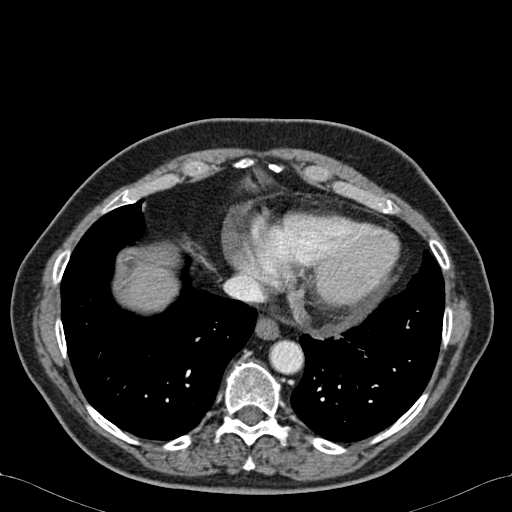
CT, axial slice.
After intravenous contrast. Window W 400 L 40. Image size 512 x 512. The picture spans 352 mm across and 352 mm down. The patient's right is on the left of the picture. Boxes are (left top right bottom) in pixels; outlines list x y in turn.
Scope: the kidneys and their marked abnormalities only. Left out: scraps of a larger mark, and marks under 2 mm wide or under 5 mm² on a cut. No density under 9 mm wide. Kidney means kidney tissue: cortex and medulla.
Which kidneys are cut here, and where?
No kidney is on this slice, which lies roughly 7 cm above the level of the kidney.
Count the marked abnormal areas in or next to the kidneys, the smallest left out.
None.